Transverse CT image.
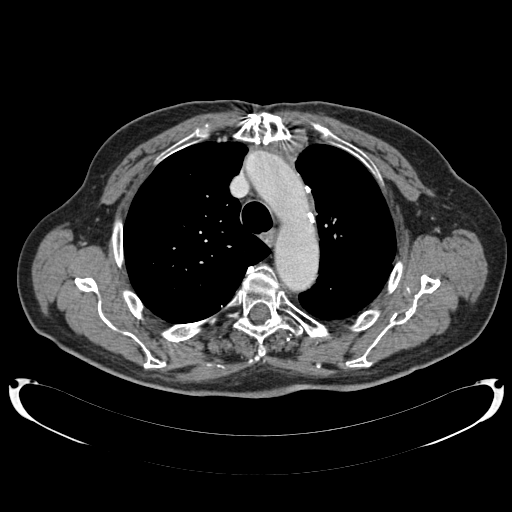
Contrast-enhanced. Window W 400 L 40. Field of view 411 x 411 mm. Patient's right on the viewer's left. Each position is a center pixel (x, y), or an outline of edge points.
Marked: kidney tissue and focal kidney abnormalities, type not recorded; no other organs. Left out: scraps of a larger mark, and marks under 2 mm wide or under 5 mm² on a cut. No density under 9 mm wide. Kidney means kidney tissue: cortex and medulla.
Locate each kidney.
The slice lies above the level of the kidneys, by about 21 cm; no kidney tissue is cut.
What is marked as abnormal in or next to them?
None.